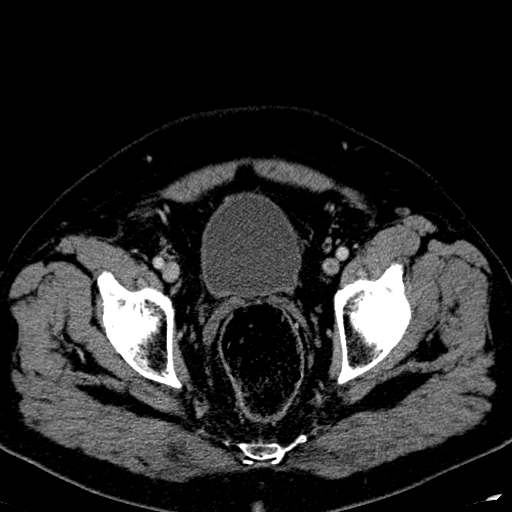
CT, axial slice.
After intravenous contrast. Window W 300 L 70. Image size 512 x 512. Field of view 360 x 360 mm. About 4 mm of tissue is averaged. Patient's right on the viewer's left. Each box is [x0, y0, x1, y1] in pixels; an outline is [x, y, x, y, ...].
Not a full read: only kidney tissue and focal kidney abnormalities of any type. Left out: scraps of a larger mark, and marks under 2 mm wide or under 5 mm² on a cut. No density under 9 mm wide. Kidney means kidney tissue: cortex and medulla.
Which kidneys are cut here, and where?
No kidney is on this slice, which lies about 16 cm below the level of the kidneys.
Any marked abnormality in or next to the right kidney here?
No.
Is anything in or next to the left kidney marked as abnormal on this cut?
No.